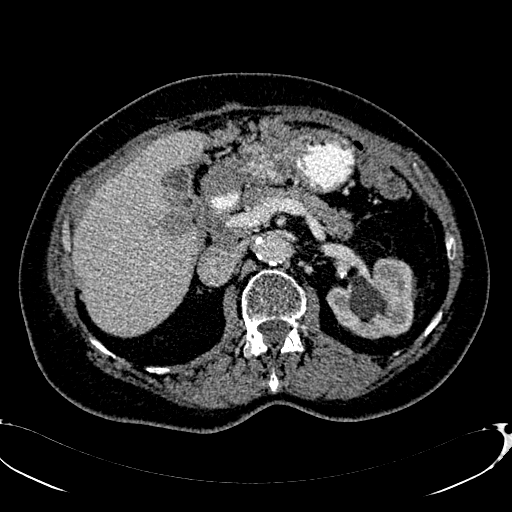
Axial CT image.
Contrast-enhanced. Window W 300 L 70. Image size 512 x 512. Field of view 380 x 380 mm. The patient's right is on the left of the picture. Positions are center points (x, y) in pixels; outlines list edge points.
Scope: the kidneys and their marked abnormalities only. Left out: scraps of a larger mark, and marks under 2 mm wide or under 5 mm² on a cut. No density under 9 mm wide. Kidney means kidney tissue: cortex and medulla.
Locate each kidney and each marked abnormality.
The right kidney is not seen on this cut. Left kidney tissue: outline (384, 258) (395, 258) (406, 263) (412, 271) (414, 322) (408, 330) (395, 336) (382, 337) (380, 339) (367, 338) (358, 334) (354, 334) (345, 328) (337, 319) (335, 311) (328, 304) (327, 295) (332, 290) (341, 287) (349, 289) (351, 291) (348, 298) (351, 303) (350, 306) (359, 320) (372, 321) (376, 318) (381, 317) (384, 312) (386, 302) (383, 296) (378, 292) (372, 283) (372, 277) (374, 274) (374, 266) (379, 260).
The left kidney shows no marked focal abnormality here.